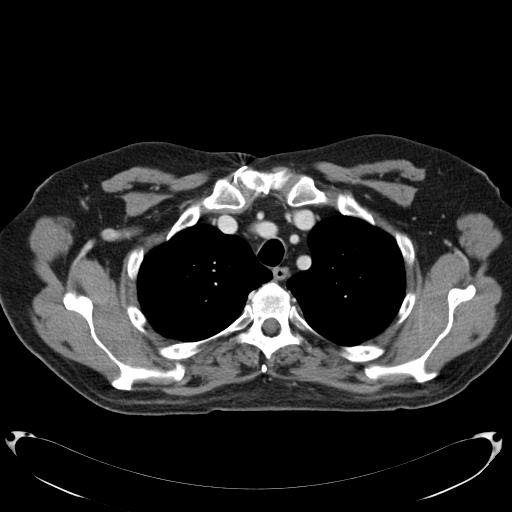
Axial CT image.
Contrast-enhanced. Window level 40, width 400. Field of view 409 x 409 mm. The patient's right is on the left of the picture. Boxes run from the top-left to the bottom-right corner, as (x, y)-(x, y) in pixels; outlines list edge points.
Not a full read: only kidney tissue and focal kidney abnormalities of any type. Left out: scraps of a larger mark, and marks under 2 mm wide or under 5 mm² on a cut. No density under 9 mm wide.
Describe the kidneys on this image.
This slice is about 21 cm above the level of the kidneys and shows no kidney.